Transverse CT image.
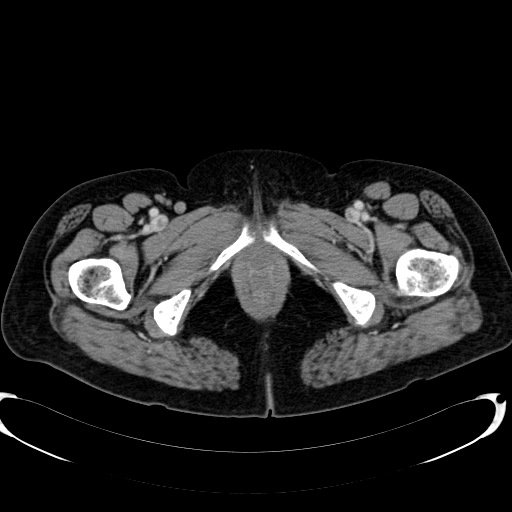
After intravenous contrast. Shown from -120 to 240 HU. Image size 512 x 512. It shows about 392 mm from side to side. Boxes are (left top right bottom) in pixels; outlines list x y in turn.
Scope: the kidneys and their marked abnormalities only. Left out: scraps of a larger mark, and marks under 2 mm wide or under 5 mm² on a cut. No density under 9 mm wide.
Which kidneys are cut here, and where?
The slice lies below the level of the kidneys, by about 21 cm; no kidney tissue is cut.
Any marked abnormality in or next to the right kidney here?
No.
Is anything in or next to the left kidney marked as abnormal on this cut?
No.